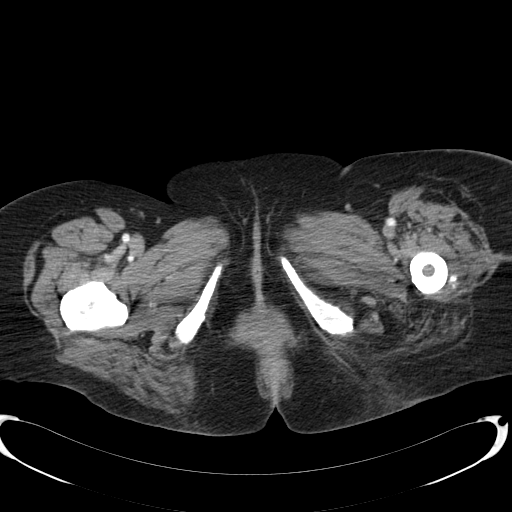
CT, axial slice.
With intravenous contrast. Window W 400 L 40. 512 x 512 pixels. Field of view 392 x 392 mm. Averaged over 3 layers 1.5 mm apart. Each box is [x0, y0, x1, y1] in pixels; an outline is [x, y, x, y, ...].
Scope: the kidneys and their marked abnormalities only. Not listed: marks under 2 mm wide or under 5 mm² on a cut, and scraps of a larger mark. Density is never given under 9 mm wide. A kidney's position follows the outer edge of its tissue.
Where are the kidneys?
This slice is roughly 25 cm below the level of the kidneys and shows no kidney.
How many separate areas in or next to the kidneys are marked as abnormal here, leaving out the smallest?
None.